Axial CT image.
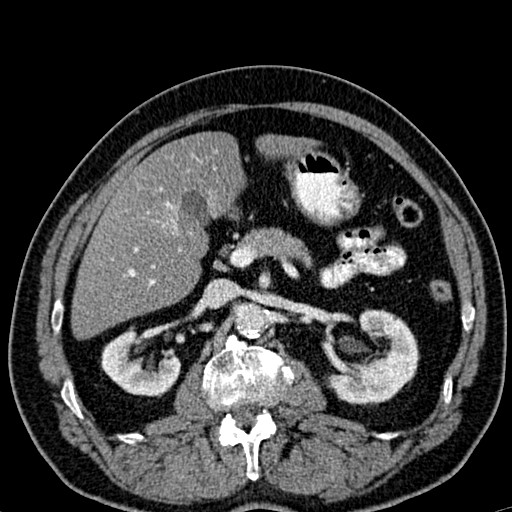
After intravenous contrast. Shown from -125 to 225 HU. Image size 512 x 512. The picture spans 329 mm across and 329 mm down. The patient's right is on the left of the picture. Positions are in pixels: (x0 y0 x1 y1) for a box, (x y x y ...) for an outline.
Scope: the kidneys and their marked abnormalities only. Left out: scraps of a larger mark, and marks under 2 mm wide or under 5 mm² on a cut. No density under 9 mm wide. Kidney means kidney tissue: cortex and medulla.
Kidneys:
Right kidney (100 329 182 397), at the level of its interpolar region. The left renal parenchyma is at (327 308 420 405), at the level of its interpolar region.
Lesion of the left kidney, at (392 315 399 321); under 5 mm on this cut.
No lesion is recorded in the right kidney on this cut.